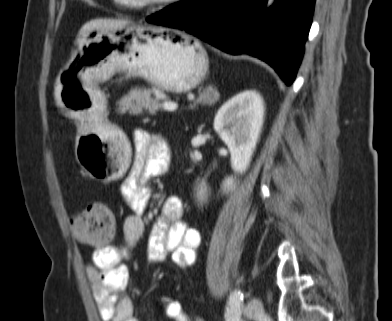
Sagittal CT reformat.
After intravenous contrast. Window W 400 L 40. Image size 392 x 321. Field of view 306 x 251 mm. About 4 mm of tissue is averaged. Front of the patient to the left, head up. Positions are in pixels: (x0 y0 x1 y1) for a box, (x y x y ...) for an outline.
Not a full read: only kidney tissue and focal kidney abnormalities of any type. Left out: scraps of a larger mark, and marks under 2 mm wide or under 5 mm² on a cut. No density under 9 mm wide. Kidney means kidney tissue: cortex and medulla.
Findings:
Left kidney tissue: in two parts, outline (197 186 207 186 208 187 208 197 204 202 200 202 196 199 196 187) and outline (245 90 258 91 261 95 265 106 264 122 260 138 256 145 255 151 252 155 248 169 244 173 241 173 236 176 235 184 232 189 226 189 224 187 225 179 229 178 233 174 233 170 231 166 231 154 226 144 214 130 214 117 219 108 230 98).